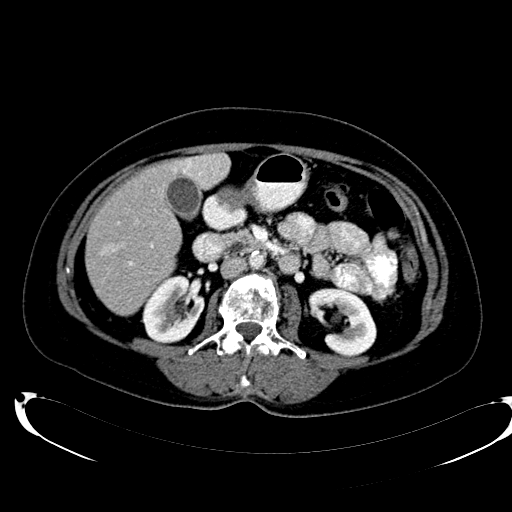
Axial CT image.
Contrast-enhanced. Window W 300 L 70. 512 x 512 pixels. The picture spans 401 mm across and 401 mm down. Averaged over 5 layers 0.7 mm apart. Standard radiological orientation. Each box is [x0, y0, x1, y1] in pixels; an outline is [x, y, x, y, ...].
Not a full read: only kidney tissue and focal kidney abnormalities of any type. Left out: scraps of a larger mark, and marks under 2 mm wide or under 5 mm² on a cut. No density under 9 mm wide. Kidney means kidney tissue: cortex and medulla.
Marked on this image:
Right kidney tissue: [142, 274, 206, 345]. The left renal parenchyma is at [308, 287, 378, 357].
No focal abnormality is recorded in either kidney on this cut.